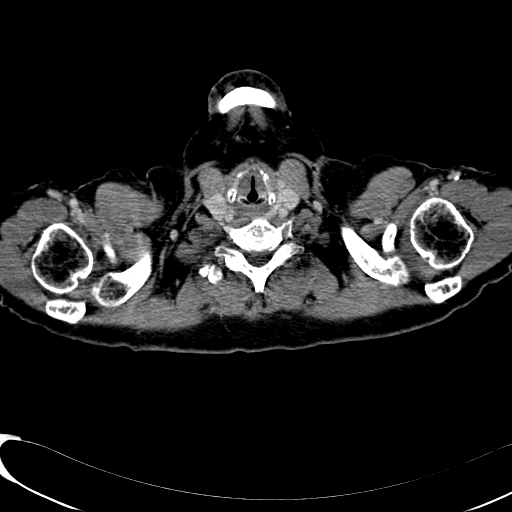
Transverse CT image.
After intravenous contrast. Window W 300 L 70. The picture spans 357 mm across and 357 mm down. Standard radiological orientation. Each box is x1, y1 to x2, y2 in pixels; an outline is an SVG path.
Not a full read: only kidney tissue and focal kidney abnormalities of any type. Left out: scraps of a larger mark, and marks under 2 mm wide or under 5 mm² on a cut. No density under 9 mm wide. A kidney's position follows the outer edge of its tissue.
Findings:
The slice lies above the level of the kidneys, by roughly 27 cm; no kidney tissue is cut.